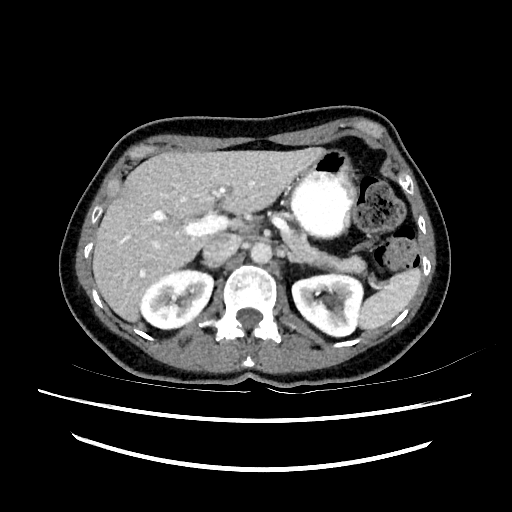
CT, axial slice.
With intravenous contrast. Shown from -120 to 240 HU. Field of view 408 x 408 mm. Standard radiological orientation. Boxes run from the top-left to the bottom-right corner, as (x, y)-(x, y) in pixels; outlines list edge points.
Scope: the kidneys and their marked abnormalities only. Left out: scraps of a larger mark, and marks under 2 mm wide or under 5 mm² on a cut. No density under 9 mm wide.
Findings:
Right kidney tissue: outline (180, 270) (197, 270) (206, 272) (213, 277) (214, 287) (210, 301) (199, 315) (190, 323) (173, 330) (162, 330) (155, 328) (151, 326) (143, 317) (141, 311) (141, 299) (147, 289) (158, 279); the slice crosses its upper third. Left kidney tissue: outline (320, 275) (349, 276) (357, 280) (363, 287) (361, 307) (357, 317) (356, 328) (351, 334) (347, 335) (346, 337) (338, 338) (326, 334) (324, 331) (312, 325) (305, 316) (303, 318) (302, 313) (299, 311) (297, 307) (295, 307) (295, 303) (291, 291) (294, 285) (300, 281).
No abnormality is recorded in either kidney on this cut.